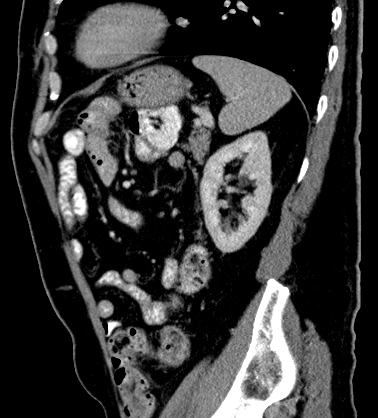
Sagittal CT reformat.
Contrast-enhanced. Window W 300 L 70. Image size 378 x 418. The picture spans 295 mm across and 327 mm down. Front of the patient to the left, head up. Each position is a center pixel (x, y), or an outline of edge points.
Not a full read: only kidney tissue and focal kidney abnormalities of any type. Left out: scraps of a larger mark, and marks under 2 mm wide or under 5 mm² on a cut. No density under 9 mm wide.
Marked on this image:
Left kidney tissue: outline (251, 132) (262, 132) (266, 136) (270, 147) (272, 191) (269, 208) (254, 235) (238, 250) (232, 253) (223, 253) (216, 247) (207, 229) (205, 213) (200, 194) (201, 181) (203, 179) (205, 165) (220, 148).
No focal lesion is recorded in the left kidney on this cut.